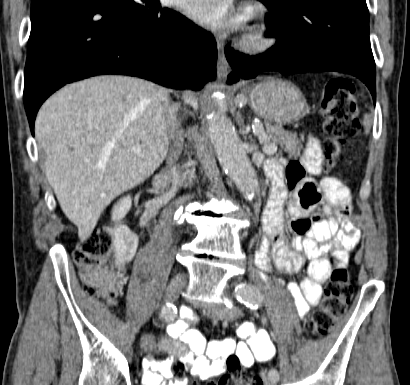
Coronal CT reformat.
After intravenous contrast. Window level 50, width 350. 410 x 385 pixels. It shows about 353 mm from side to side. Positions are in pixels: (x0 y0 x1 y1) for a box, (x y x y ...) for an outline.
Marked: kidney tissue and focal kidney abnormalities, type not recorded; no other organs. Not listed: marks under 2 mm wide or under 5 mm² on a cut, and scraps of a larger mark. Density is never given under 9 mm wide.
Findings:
Right kidney tissue: in two parts, outline (117 224 126 225 128 227 128 229 138 239 138 249 136 250 135 257 132 261 130 261 126 265 121 267 114 265 113 255 110 252 113 243 113 238 111 230) and outline (126 195 130 195 132 199 131 209 128 210 128 212 124 219 119 223 115 223 112 219 113 207 122 197 124 197). The left kidney is not seen on this cut.